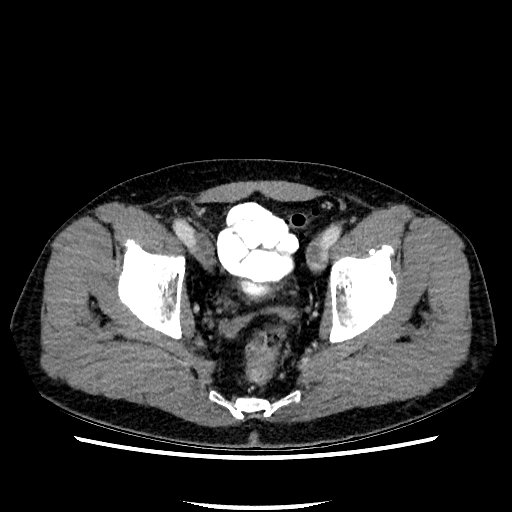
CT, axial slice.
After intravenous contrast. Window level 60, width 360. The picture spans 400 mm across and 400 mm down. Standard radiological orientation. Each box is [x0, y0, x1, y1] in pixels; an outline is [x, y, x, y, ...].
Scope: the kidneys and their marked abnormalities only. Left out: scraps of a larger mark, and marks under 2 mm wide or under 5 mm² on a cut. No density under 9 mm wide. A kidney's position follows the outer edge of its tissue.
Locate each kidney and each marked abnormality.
No kidney is on this slice, which lies about 17 cm below the level of the kidneys.